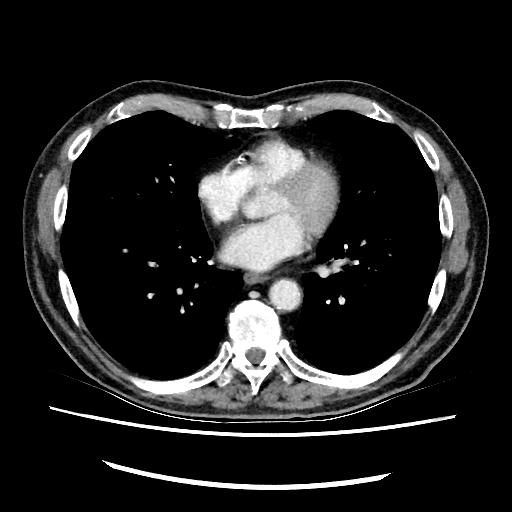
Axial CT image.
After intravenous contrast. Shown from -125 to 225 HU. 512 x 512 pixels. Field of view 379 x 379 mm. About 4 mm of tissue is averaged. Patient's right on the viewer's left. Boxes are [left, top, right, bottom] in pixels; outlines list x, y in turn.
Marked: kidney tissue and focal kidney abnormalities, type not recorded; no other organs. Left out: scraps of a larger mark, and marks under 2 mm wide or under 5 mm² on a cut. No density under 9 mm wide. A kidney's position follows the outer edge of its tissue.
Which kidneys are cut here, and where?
No kidney is on this slice, which lies about 11 cm above the level of the kidneys.
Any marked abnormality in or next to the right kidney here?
No.
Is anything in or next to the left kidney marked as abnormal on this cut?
No.